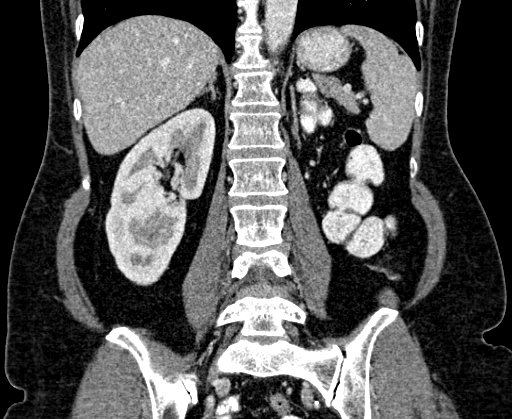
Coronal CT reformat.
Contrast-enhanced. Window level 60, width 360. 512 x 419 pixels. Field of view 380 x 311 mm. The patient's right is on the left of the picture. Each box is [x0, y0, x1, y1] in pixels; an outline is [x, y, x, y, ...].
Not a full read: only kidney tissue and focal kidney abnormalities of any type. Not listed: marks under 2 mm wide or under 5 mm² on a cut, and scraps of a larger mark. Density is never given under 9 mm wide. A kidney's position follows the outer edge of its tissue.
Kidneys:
Right kidney tissue: outline [198, 108, 211, 113, 216, 124, 216, 137, 207, 182, 199, 198, 195, 198, 187, 203, 186, 224, 183, 236, 170, 260, 169, 265, 161, 277, 157, 281, 149, 284, 134, 283, 130, 281, 115, 264, 115, 260, 110, 252, 108, 238, 105, 235, 105, 217, 111, 207, 111, 194, 116, 174, 122, 161, 130, 149, 144, 136, 164, 124, 178, 113]. The left renal fossa holds no kidney.
No focal abnormality is marked in the right kidney on this image.